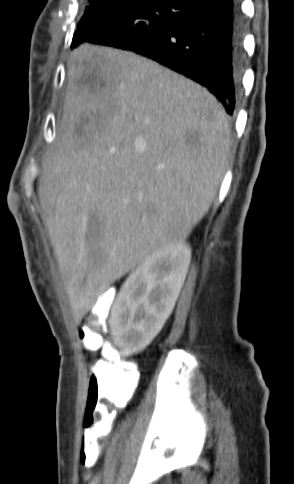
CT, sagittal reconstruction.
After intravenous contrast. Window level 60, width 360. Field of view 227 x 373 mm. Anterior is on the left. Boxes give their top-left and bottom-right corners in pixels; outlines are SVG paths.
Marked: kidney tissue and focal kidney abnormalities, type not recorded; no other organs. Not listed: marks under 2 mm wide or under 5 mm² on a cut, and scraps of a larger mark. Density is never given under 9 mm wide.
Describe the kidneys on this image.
Right kidney tissue: x1=108 y1=242 x2=192 y2=356.
No lesion is recorded in the right kidney on this cut.